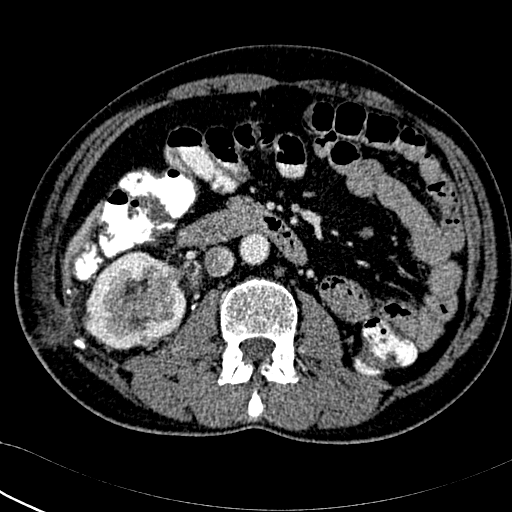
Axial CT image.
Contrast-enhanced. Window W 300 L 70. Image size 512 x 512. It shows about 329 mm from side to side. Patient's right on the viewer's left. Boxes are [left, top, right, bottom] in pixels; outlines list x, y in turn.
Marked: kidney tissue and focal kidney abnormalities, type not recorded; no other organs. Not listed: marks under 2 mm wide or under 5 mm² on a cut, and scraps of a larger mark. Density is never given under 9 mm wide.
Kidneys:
Right kidney tissue: [84, 249, 188, 350], at the level of its lower pole. No left kidney on this image.
The right kidney has an abnormality of 52 mm, outline [122, 272, 127, 272, 129, 274, 129, 278, 127, 281, 126, 289, 122, 294, 122, 299, 124, 301, 119, 302, 119, 303, 139, 303, 139, 301, 145, 297, 144, 293, 148, 290, 148, 281, 152, 279, 164, 280, 171, 284, 172, 289, 170, 294, 176, 298, 173, 307, 176, 316, 175, 319, 155, 327, 150, 327, 140, 335, 131, 334, 125, 338, 115, 338, 108, 335, 105, 332, 105, 323, 115, 314, 113, 313, 106, 311, 104, 298, 112, 288, 113, 282, 115, 281, 116, 277]; about 75 HU inside, lower than the kidney tissue beside it (about 145 HU).